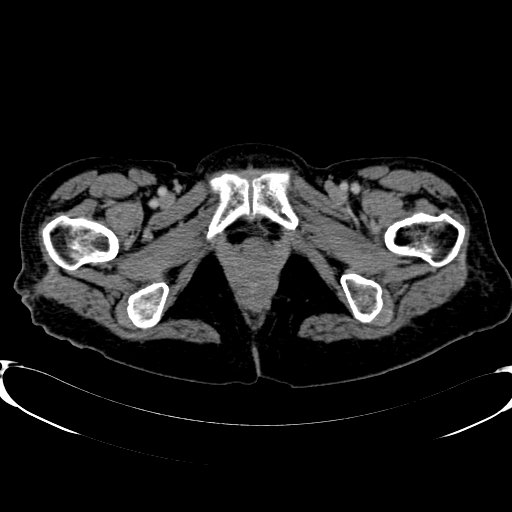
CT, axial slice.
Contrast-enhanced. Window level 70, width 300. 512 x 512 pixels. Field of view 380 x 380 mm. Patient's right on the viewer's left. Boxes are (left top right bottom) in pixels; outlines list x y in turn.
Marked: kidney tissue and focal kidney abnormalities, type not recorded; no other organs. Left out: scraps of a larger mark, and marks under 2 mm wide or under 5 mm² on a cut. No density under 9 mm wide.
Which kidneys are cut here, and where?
This slice is roughly 18 cm below the level of the kidneys and shows no kidney.
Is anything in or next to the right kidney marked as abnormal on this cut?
No.
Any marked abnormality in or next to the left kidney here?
No.